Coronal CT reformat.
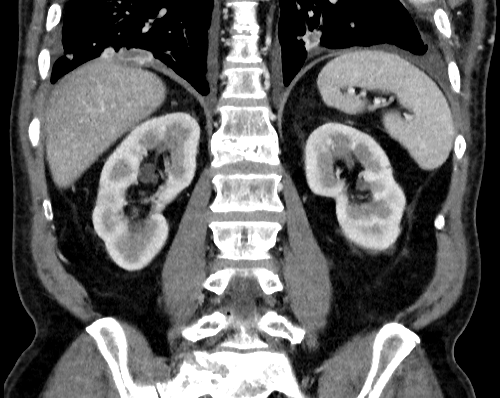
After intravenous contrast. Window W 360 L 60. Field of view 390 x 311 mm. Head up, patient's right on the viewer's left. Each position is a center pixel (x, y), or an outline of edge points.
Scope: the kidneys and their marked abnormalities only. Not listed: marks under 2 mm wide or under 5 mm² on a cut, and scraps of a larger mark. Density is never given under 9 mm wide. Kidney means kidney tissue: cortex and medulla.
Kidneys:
Right kidney tissue: outline (171, 112) (189, 113) (193, 118) (196, 119) (200, 129) (200, 136) (197, 145) (197, 153) (195, 159) (195, 172) (193, 179) (187, 188) (183, 190) (165, 207) (168, 230) (166, 240) (163, 246) (151, 262) (142, 270) (128, 271) (120, 267) (112, 259) (105, 248) (103, 240) (96, 232) (93, 223) (92, 218) (97, 202) (98, 190) (100, 188) (102, 170) (104, 168) (106, 160) (110, 157) (111, 154) (133, 129) (150, 119). Left kidney tissue: outline (327, 122) (337, 122) (348, 125) (372, 137) (381, 147) (389, 159) (390, 165) (387, 167) (393, 170) (394, 179) (405, 196) (405, 209) (400, 221) (399, 235) (393, 245) (383, 251) (369, 250) (364, 247) (358, 246) (348, 240) (344, 236) (339, 225) (338, 218) (336, 216) (336, 203) (334, 199) (330, 197) (322, 197) (316, 195) (311, 190) (308, 184) (305, 170) (305, 149) (307, 140) (316, 128).
Abnormality of the left kidney, at center (389, 167); smaller than 5 mm in this plane.
The right kidney shows no marked abnormality here.